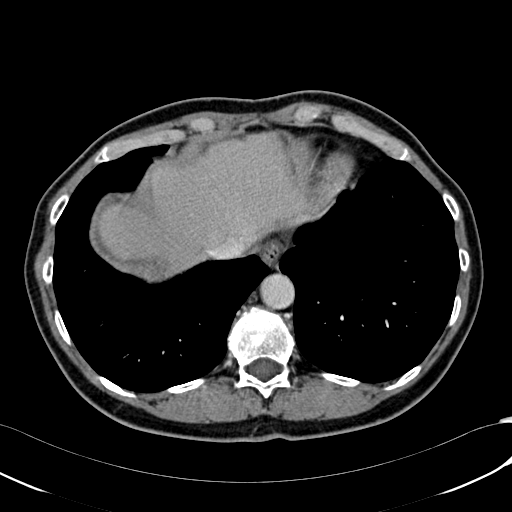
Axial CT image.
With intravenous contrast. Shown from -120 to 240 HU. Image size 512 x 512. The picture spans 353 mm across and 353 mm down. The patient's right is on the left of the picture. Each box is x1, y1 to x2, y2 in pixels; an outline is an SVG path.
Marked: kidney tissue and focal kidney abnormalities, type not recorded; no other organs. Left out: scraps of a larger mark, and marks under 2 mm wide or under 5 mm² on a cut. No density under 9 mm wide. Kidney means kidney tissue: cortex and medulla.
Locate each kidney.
No kidney is on this slice, which lies roughly 4 cm above the level of the kidneys.
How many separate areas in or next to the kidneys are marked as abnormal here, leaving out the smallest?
None.